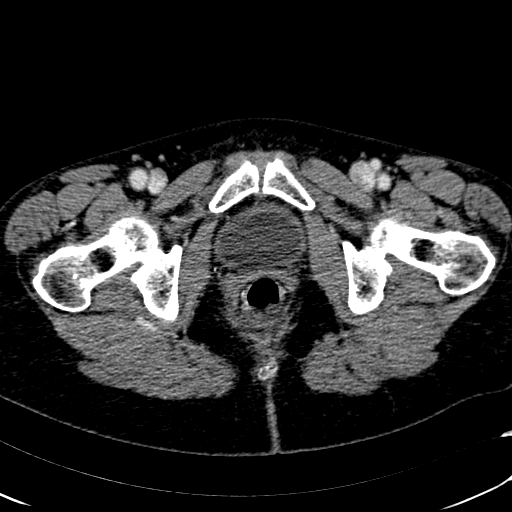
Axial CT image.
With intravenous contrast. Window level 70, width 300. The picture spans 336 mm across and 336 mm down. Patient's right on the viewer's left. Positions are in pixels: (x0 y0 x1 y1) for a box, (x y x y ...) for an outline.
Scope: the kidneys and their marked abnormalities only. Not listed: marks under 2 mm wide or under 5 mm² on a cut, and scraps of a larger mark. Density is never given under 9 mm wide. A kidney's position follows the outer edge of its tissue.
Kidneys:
The slice lies below the level of the kidneys, by roughly 18 cm; no kidney tissue is cut.